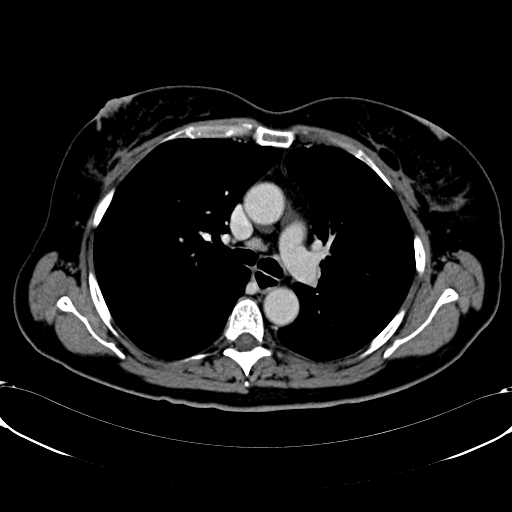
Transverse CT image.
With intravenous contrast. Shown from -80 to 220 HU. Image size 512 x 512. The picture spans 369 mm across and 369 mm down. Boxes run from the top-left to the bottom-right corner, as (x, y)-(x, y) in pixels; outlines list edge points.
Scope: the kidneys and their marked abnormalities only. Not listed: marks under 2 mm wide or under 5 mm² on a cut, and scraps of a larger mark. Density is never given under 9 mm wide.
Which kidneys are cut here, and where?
This slice is roughly 15 cm above the level of the kidneys and shows no kidney.
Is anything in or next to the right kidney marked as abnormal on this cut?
No.
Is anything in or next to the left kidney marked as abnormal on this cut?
No.